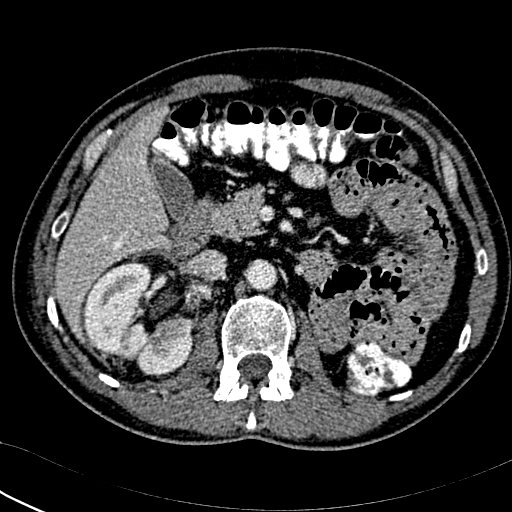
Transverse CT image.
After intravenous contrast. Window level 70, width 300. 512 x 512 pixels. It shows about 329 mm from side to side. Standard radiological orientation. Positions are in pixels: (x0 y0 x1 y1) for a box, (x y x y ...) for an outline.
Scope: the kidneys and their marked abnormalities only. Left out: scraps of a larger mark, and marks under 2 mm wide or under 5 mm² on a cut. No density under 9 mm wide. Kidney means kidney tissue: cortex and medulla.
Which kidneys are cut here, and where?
Right kidney tissue: outline (128 264 143 264 142 265 145 266 144 267 148 270 148 280 146 288 136 300 131 311 130 321 133 325 142 325 146 328 146 331 148 333 150 333 157 329 157 337 160 340 165 342 168 338 180 336 185 333 184 324 178 321 177 318 188 318 190 320 191 317 193 319 193 329 191 331 190 337 190 349 181 366 174 372 149 373 145 370 142 370 137 364 134 355 128 358 123 355 117 355 111 352 97 349 96 343 90 339 87 333 87 302 93 286 100 278 104 277 113 269), cut through its interpolar region. The left renal fossa holds no kidney.
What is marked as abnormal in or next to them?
- Right renal lesion, at (87 338 97 348); seen only at its margin on this cut.
- Lesion of the right kidney, medial part, 19 x 14 mm, at (155 316 186 343); average density 80 HU, lower than the kidney tissue beside it (about 115 HU).